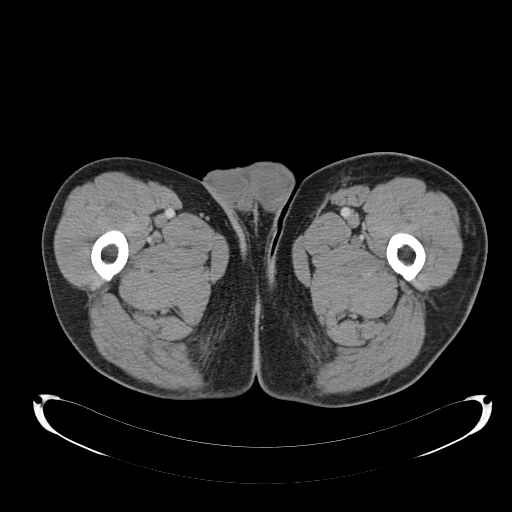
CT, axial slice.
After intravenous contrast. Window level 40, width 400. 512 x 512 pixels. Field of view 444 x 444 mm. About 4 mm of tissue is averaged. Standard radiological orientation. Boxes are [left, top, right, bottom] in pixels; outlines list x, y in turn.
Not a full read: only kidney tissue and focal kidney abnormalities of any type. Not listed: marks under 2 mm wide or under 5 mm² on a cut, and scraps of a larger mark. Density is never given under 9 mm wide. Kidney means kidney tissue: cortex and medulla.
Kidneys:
No kidney is on this slice, which lies about 27 cm below the level of the kidneys.